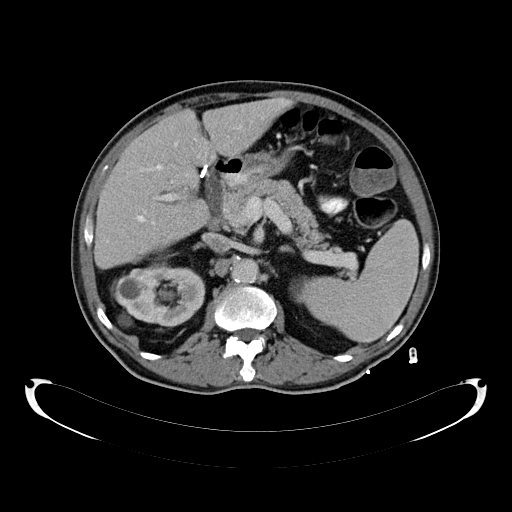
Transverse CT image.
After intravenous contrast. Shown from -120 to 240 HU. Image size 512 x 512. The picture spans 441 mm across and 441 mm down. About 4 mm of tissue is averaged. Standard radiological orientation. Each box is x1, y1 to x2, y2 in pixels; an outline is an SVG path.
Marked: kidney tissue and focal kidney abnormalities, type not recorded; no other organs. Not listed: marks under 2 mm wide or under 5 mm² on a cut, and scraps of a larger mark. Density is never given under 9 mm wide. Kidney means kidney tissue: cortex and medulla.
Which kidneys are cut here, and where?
Right kidney tissue: outline M170 266L174 269H188L201 277L204 282L205 296L202 304L200 308L194 312L188 320L173 326H163L160 323H147L139 318H134L116 300V284L122 277L138 269L162 268Z. On the left, this cut meets only the lesion; it joins the kidney tissue on other slices.
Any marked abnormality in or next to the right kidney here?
Yes. Lesion of the right kidney, posterolateral part, 17 by 14 mm, at x1=115 y1=310 x2=135 y2=330; average density 5 HU, close to water in density, lower than the kidney tissue beside it (about 135 HU). 20 by 17 mm lesion of the right kidney, lateral part, at x1=118 y1=278 x2=142 y2=300; about 15 HU inside, close to water in density. Lesion of the right kidney, lateral part, 8 by 6 mm, at x1=132 y1=300 x2=143 y2=311. 19 by 15 mm lesion of the right kidney, anterior part, at x1=147 y1=251 x2=170 y2=270; mean about 0 HU, darker than the nearby kidney tissue (about 105 HU).
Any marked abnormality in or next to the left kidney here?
Yes. The left kidney has a lesion of 23 by 14 mm, at x1=287 y1=274 x2=306 y2=302; about 0 HU inside.